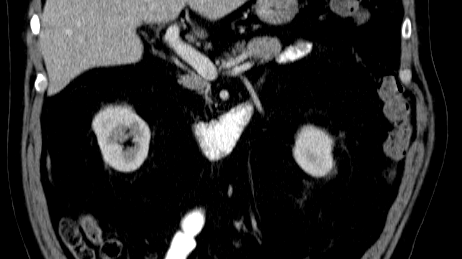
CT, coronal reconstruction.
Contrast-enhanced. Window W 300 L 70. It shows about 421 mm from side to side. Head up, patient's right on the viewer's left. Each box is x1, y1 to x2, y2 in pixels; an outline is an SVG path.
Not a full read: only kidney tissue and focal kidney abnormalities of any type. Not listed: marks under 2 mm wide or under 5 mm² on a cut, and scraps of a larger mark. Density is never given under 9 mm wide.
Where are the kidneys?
Right kidney tissue: outline M118 104H128L148 124L151 132L148 157L140 168L133 172H120L113 169L106 163L98 143L97 136L93 129V119L96 114H98L101 110L105 108L113 107Z. Left kidney tissue: outline M303 127H318L327 131L330 135L333 141L332 155L334 159L331 167V171L328 175L323 177H313L308 175L302 170L295 160L293 153L294 151L292 148Z.
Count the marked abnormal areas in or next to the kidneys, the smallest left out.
None to list on this cut.
No abnormality is recorded in the left kidney on this cut.